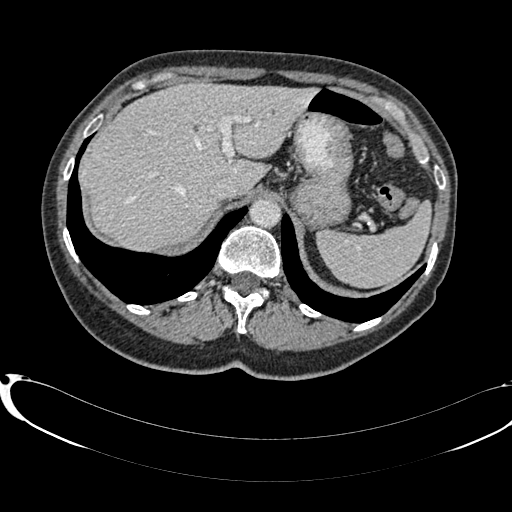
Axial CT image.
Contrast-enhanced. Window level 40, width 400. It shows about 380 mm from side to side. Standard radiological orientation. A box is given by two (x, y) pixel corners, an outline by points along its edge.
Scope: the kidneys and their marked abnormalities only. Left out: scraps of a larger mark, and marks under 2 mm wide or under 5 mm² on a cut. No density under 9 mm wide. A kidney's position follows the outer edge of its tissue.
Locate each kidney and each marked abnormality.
The slice lies above the level of the kidneys, by roughly 3 cm; no kidney tissue is cut.